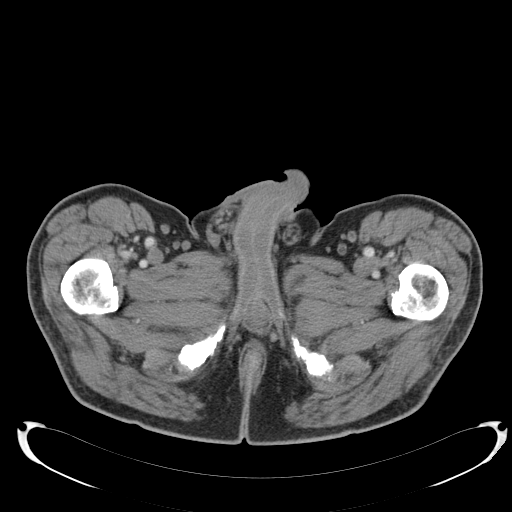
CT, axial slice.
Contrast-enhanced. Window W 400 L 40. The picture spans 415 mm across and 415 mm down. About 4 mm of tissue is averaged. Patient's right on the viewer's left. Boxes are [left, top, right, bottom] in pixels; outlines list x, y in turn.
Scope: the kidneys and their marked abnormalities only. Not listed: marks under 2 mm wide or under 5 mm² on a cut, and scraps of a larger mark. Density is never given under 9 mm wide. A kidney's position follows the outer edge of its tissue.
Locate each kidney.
No kidney is on this slice, which lies about 23 cm below the level of the kidneys.
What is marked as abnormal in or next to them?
None.